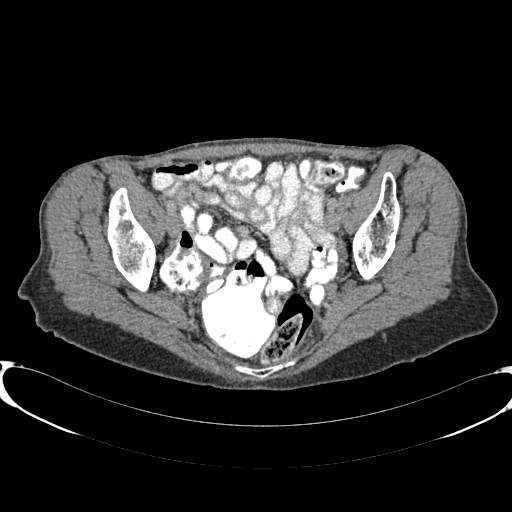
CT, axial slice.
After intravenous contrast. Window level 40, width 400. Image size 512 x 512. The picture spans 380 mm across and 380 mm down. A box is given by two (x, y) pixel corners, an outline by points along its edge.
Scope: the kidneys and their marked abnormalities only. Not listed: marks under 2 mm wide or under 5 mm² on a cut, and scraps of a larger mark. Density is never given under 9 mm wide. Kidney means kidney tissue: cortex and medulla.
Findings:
The slice lies below the level of the kidneys, by about 11 cm; no kidney tissue is cut.